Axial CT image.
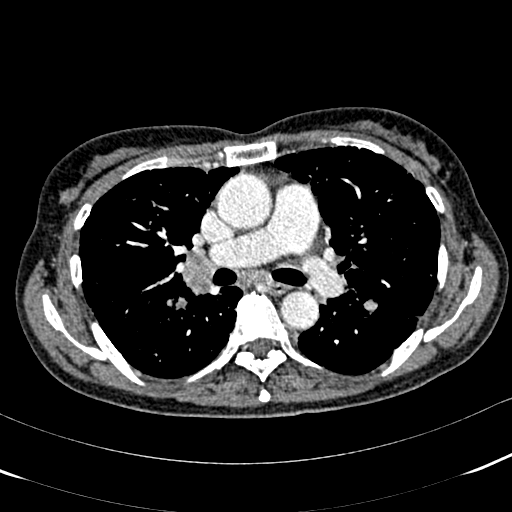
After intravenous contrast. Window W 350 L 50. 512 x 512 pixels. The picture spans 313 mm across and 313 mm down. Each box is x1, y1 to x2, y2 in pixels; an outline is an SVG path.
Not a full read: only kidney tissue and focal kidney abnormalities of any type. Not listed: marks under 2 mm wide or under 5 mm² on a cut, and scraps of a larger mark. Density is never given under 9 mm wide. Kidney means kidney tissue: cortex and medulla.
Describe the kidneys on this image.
This slice is roughly 12 cm above the level of the kidneys and shows no kidney.